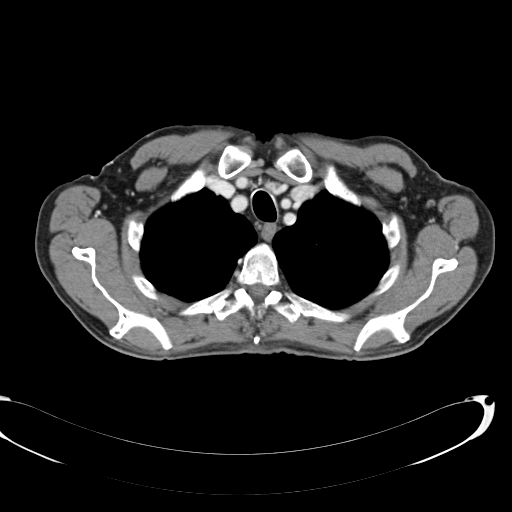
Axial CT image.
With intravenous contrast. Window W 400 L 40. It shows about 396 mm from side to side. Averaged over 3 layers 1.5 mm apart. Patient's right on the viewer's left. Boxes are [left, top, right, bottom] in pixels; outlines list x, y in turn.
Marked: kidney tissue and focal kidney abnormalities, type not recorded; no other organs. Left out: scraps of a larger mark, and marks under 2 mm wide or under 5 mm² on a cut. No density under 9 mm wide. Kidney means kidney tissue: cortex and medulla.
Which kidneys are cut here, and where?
The slice lies above the level of the kidney, by about 23 cm; no kidney tissue is cut.
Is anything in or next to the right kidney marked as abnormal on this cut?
No.
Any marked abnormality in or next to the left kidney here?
No.